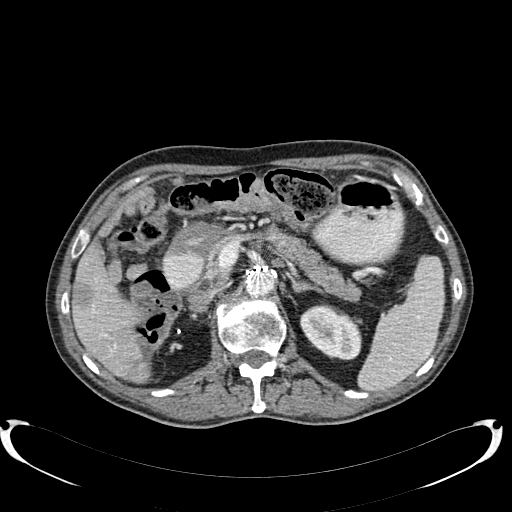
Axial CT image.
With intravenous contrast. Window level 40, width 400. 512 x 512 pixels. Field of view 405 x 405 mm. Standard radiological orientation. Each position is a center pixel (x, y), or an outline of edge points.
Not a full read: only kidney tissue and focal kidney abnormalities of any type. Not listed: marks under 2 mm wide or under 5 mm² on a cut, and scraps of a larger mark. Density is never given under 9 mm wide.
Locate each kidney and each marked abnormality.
The right kidney is not seen on this cut. Left kidney tissue: outline (314, 307) (329, 307) (332, 310) (334, 310) (337, 314) (349, 317) (357, 325) (360, 334) (360, 350) (357, 357) (353, 359) (340, 359) (329, 357) (323, 351) (316, 348) (311, 343) (302, 329) (301, 317) (306, 311), cut through its upper pole.
No focal abnormality is recorded in the left kidney on this cut.